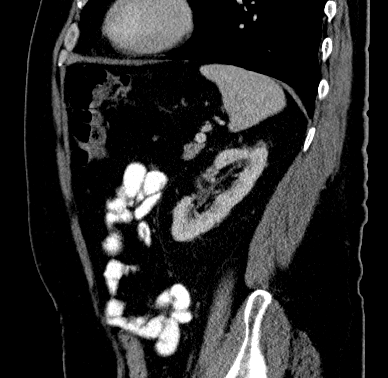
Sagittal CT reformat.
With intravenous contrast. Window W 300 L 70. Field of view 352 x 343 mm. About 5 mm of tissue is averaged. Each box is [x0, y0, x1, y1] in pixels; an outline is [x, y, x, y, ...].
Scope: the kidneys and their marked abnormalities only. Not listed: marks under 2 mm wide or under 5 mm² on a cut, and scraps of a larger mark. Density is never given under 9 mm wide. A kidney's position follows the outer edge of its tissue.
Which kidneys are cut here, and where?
Left kidney tissue: outline [256, 144, 263, 144, 267, 148, 267, 166, 259, 176, 252, 190, 239, 201, 226, 216, 209, 231, 189, 240, 175, 240, 172, 234, 172, 225, 174, 221, 174, 211, 177, 204, 184, 198, 192, 197, 190, 213, 193, 216, 202, 214, 210, 207, 222, 192, 232, 185, 237, 178, 238, 173, 248, 163, 246, 160, 242, 160, 221, 169, 207, 171, 206, 169, 213, 165, 217, 155, 230, 148, 249, 148, 254, 147].
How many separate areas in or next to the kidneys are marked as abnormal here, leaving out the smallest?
None to list on this cut.